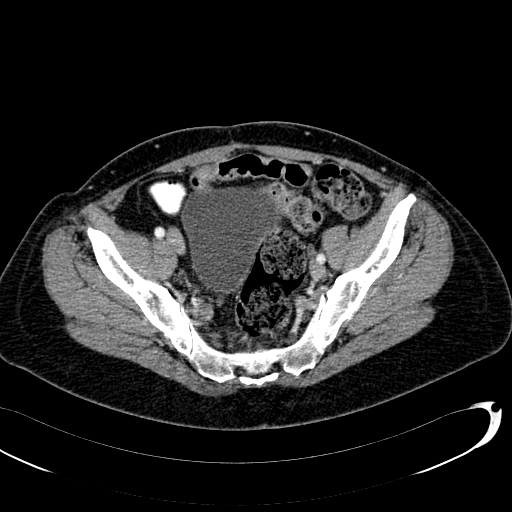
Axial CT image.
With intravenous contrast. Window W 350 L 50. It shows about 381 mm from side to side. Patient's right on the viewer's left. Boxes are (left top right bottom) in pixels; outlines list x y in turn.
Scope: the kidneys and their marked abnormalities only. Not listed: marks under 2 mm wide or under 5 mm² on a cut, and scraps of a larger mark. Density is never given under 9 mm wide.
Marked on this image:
No kidney is on this slice, which lies roughly 9 cm below the level of the kidneys.